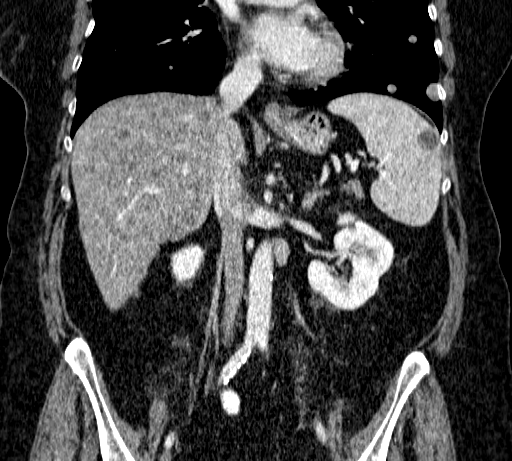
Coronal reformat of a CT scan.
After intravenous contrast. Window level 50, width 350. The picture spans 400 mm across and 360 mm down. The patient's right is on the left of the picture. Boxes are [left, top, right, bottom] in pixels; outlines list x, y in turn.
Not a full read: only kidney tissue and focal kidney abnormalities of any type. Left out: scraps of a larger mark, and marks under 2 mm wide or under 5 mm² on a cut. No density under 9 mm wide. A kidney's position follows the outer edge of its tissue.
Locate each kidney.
Right kidney [171, 244, 204, 284]. Left kidney tissue: [306, 213, 396, 313].
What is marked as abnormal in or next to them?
8 mm focal lesion of the left kidney, at [346, 222, 357, 231].
No focal lesion is recorded in the right kidney on this cut.